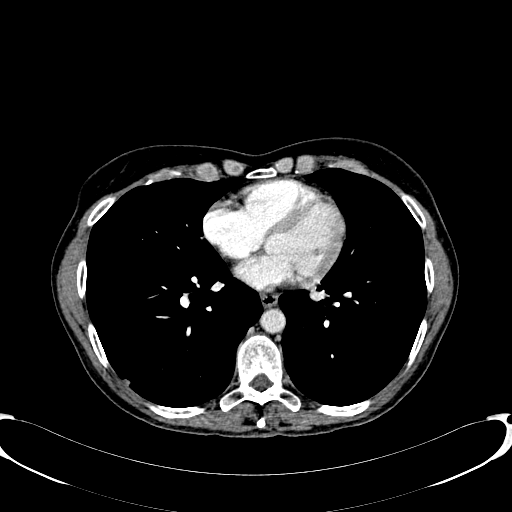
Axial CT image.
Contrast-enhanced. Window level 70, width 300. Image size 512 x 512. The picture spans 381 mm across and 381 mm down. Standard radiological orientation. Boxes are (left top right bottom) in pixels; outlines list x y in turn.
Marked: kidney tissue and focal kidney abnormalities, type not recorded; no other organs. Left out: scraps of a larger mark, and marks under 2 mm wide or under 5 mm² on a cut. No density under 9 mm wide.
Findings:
The slice lies above the level of the kidneys, by about 9 cm; no kidney tissue is cut.